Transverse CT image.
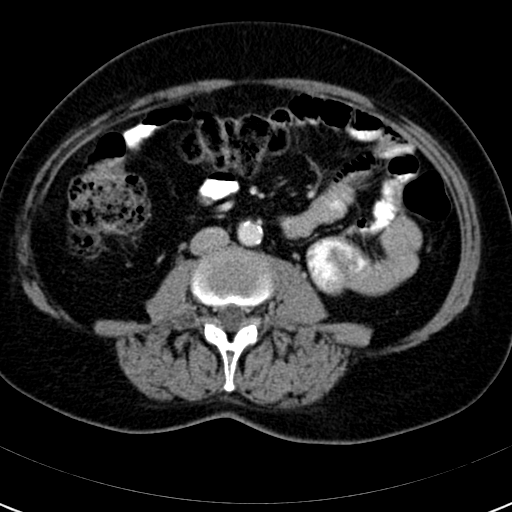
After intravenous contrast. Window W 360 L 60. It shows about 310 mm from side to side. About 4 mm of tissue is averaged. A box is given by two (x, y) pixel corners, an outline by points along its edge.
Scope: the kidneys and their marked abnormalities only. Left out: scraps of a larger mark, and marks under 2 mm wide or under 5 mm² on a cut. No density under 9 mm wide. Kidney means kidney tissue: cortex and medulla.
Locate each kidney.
The slice lies below the level of the kidneys, by less than 3 cm; no kidney tissue is cut.
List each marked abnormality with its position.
None.